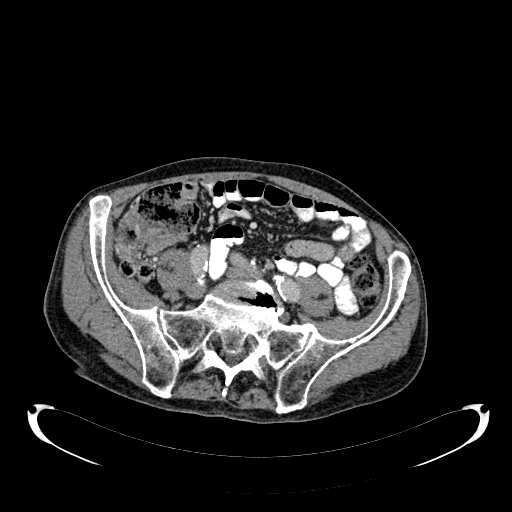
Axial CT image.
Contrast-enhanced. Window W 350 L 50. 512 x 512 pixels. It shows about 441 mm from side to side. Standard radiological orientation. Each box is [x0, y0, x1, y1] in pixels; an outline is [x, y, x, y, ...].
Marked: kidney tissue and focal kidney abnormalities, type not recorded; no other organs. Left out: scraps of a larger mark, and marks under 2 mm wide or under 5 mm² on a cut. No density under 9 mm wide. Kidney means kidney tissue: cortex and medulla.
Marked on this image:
This slice is less than 3 cm below the level of the kidneys and shows no kidney.